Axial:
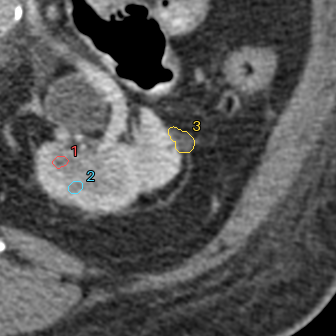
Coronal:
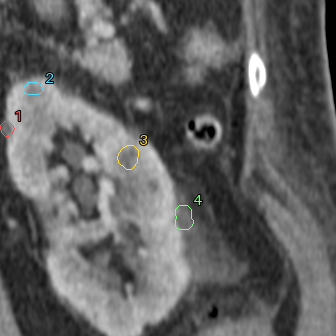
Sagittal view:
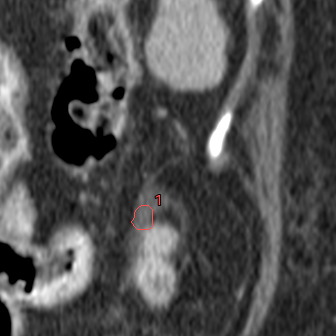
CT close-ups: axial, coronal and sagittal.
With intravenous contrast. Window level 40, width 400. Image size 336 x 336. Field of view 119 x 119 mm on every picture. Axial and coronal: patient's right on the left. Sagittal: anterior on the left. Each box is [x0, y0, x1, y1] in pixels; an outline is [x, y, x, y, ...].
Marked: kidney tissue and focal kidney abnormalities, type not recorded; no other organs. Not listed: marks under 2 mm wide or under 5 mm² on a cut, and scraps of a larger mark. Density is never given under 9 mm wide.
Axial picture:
Left kidney tissue: outline [146, 106, 149, 106, 150, 109, 161, 118, 161, 122, 170, 129, 170, 134, 177, 148, 181, 152, 181, 171, 177, 173, 177, 177, 169, 185, 160, 187, 155, 192, 142, 194, 132, 206, 124, 210, 117, 210, 113, 215, 93, 215, 89, 210, 82, 210, 76, 206, 59, 203, 57, 199, 48, 194, 45, 189, 36, 182, 36, 175, 34, 173, 34, 156, 36, 150, 44, 144, 51, 144, 53, 140, 67, 140, 69, 144, 75, 144, 80, 147, 96, 147, 101, 144, 132, 144, 136, 138, 136, 122, 138, 120, 138, 113]; the slice crosses its mid portion.
1. Left renal abnormality, smaller than 5 mm in this plane.
2. Abnormality of the left kidney, under 5 mm on this cut.
3. The left kidney has an abnormality of 10 x 6 mm, lateral part.
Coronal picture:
Left kidney tissue: outline [22, 76, 46, 76, 65, 91, 76, 93, 81, 100, 88, 102, 98, 110, 103, 110, 117, 119, 124, 126, 137, 134, 144, 136, 156, 149, 172, 178, 176, 202, 175, 221, 181, 237, 182, 251, 186, 263, 187, 285, 183, 296, 174, 307, 168, 319, 157, 325, 150, 326, 141, 335, 102, 335, 89, 322, 84, 320, 57, 295, 52, 286, 52, 282, 48, 278, 45, 268, 45, 259, 51, 244, 51, 220, 56, 216, 74, 223, 83, 230, 82, 238, 76, 244, 76, 247, 70, 252, 71, 267, 77, 270, 79, 268, 78, 263, 87, 262, 92, 269, 104, 272, 103, 281, 111, 284, 111, 288, 114, 291, 124, 291, 128, 288, 135, 287, 138, 284, 140, 276, 140, 241, 136, 228, 130, 221, 126, 220, 123, 210, 118, 203, 120, 189, 113, 184, 110, 178, 100, 172, 100, 167, 96, 163, 98, 159, 95, 155, 93, 146, 89, 138, 82, 134, 82, 129, 80, 127, 66, 127, 62, 130, 57, 135, 53, 151, 48, 158, 48, 167, 52, 171, 55, 179, 55, 201, 53, 204, 36, 204, 23, 194, 19, 187, 14, 185, 9, 168, 9, 138, 13, 129, 7, 121, 7, 101, 12, 84].
1. Abnormality of the left kidney, smaller than 5 mm in this plane.
2. Left renal abnormality, upper pole.
3. The left kidney has an abnormality of 8 x 6 mm, lateral part.
4. Abnormality of the left kidney, lateral part, 8 x 6 mm.
Marked but not outlined on the picture:
Left renal abnormality, at [68, 260, 82, 272]; smaller than 5 mm in this plane.
Abnormality of the left kidney, at [146, 180, 160, 192]; smaller than 5 mm in this plane.
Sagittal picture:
Left kidney tissue: outline [155, 224, 167, 225, 173, 230, 178, 239, 178, 246, 174, 252, 172, 260, 174, 270, 178, 277, 178, 285, 169, 302, 164, 305, 149, 304, 141, 295, 135, 281, 136, 263, 144, 249, 145, 239, 149, 230].
1. 8 x 7 mm abnormality of the left kidney.
Axial [168, 126, 195, 153], coronal [175, 205, 194, 230] and sagittal [131, 205, 153, 230] show the same abnormality: left kidney, lateral part, at the junction of the lower pole and mid portion, transverse 8 mm, AP 8 mm, craniocaudal 7 mm.